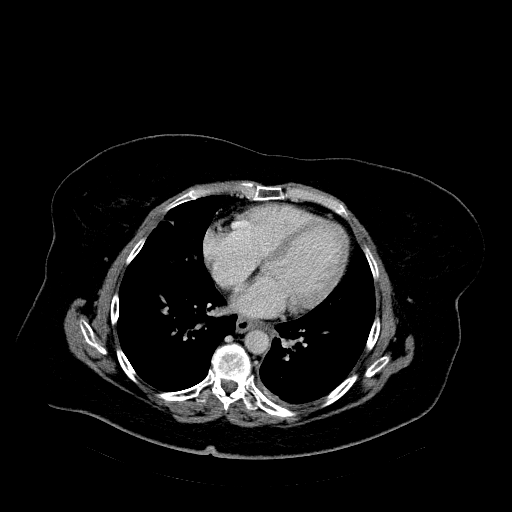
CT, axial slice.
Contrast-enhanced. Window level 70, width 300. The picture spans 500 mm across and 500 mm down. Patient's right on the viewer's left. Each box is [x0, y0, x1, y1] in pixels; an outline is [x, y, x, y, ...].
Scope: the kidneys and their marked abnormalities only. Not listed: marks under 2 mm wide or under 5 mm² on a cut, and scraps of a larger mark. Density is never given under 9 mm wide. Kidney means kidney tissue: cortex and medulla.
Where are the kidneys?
The slice lies above the level of the kidneys, by roughly 11 cm; no kidney tissue is cut.
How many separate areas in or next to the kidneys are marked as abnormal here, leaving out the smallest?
None.